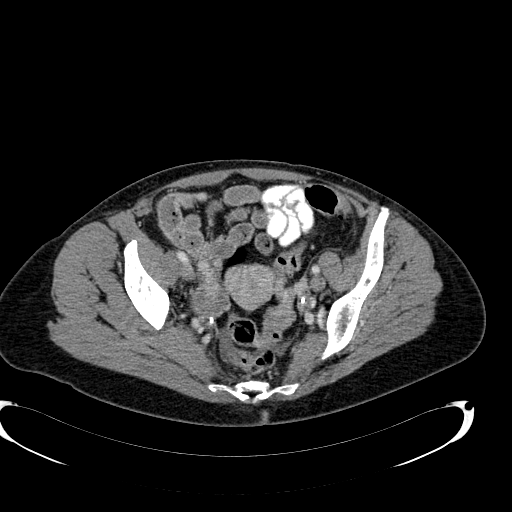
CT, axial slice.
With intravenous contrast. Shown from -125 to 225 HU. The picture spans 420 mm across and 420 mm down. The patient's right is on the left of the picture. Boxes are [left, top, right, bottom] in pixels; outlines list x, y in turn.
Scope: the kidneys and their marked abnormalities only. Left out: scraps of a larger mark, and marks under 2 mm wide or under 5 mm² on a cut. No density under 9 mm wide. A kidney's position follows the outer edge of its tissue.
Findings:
The slice lies below the level of the kidneys, by about 13 cm; no kidney tissue is cut.